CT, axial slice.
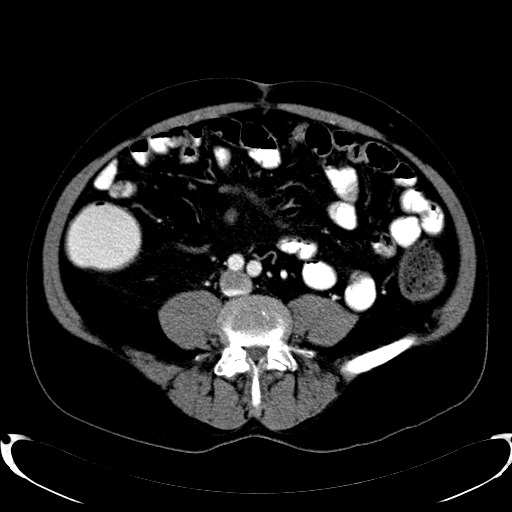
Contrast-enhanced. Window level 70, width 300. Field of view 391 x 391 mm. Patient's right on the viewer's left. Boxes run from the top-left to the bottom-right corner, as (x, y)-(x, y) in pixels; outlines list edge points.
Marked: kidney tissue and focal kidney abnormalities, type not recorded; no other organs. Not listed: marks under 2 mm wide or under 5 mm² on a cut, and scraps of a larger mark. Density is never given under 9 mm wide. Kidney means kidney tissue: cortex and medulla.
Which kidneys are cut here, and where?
The slice lies below the level of the kidney, by less than 3 cm; no kidney tissue is cut.
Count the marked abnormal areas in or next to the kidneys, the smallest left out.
None.